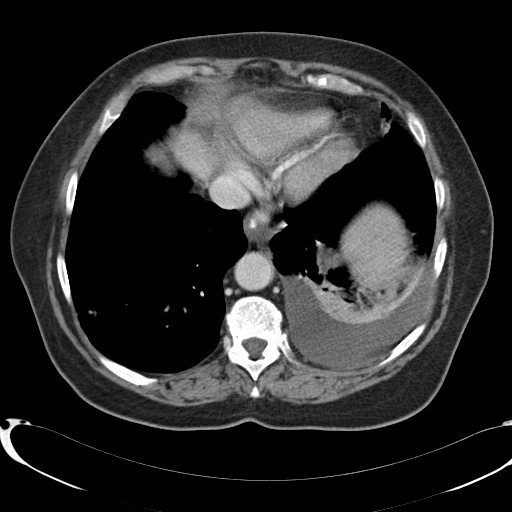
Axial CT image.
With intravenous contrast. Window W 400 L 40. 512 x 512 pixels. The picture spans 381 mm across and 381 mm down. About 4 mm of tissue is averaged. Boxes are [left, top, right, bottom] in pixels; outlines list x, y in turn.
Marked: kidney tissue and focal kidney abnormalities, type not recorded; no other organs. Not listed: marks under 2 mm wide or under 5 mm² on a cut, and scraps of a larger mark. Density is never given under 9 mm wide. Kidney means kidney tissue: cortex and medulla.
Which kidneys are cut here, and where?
No kidney is on this slice, which lies about 4 cm above the level of the kidneys.
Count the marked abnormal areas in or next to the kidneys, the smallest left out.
None.